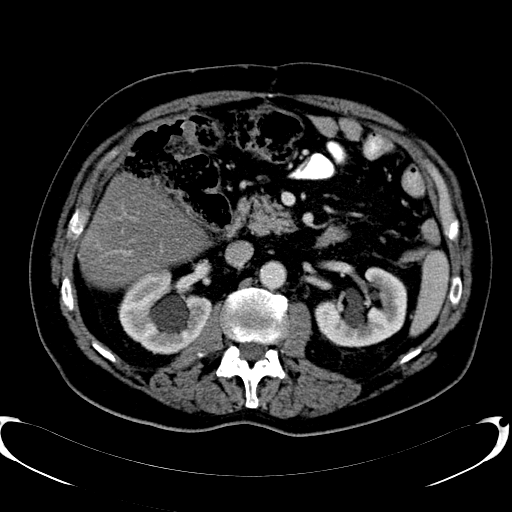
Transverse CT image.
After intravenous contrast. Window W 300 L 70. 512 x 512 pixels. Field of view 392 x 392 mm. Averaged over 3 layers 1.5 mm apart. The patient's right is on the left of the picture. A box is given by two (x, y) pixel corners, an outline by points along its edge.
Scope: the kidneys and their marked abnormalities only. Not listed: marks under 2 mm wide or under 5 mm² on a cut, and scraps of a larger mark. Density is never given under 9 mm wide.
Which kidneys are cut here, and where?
Right kidney (118, 268)-(214, 356). The left renal parenchyma is at (314, 266)-(410, 348); the slice crosses its mid portion.
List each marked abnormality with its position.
No focal abnormality is marked in the right kidney on this image.